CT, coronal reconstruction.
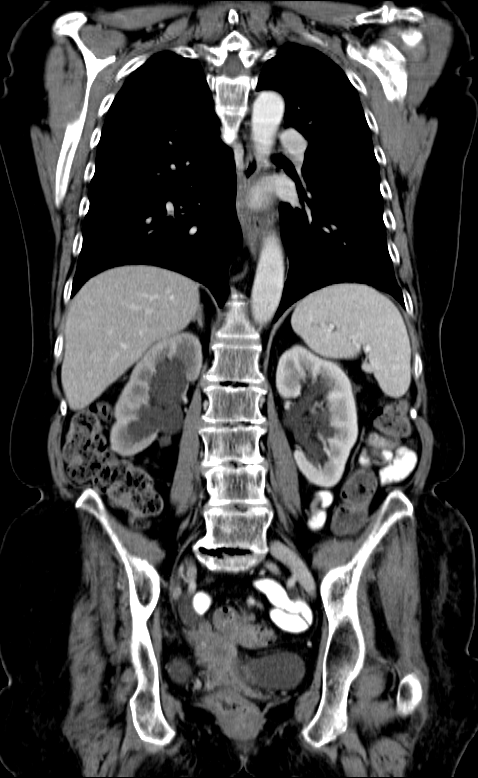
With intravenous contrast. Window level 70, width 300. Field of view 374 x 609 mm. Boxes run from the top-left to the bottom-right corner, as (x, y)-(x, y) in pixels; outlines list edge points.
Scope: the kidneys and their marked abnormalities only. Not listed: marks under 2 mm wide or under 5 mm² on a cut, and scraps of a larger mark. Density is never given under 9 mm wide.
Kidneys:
Right kidney (109, 330)-(204, 460). Left kidney tissue: (274, 344)-(360, 490).
No focal abnormality is recorded in either kidney on this cut.